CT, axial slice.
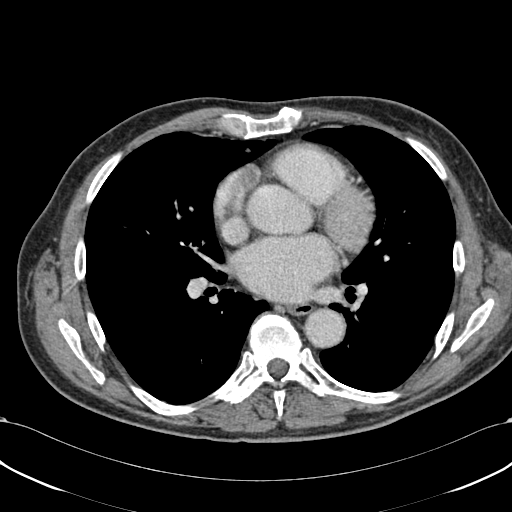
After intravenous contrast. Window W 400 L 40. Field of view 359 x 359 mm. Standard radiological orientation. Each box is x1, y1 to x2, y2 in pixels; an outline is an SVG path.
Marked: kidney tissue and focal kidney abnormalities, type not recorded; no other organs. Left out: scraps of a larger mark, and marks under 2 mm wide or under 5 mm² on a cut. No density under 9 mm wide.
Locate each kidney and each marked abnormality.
No kidney is on this slice, which lies about 14 cm above the level of the kidneys.